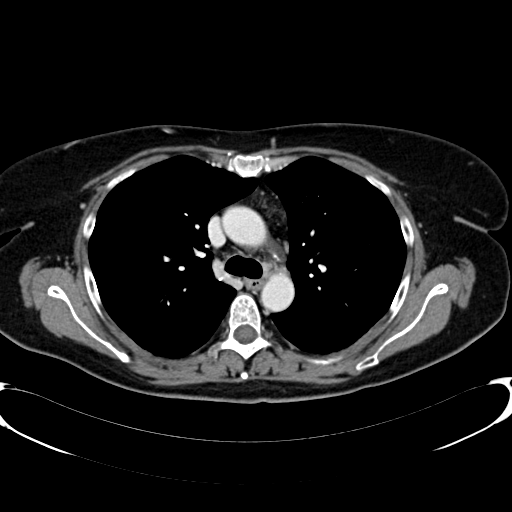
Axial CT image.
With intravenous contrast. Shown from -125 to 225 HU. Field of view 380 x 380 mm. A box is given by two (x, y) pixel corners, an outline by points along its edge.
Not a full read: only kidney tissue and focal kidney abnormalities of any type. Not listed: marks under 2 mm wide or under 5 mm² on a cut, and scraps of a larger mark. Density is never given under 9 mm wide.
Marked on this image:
No kidney is on this slice, which lies about 18 cm above the level of the kidney.